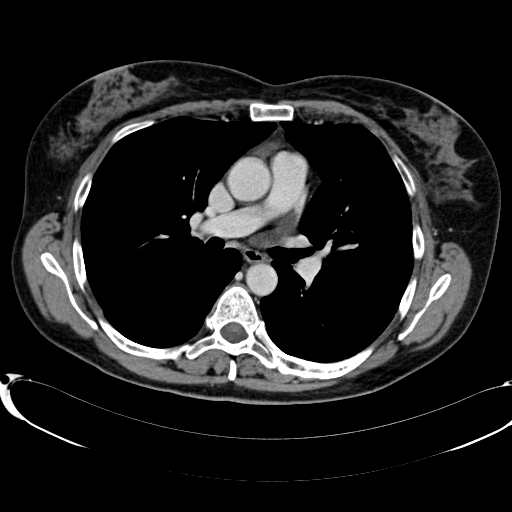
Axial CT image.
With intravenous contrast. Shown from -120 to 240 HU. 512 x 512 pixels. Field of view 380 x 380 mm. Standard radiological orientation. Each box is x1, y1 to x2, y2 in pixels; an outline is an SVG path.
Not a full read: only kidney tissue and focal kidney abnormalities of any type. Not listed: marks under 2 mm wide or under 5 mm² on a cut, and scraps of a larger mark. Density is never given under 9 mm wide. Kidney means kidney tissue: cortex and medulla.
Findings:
This slice is roughly 17 cm above the level of the kidneys and shows no kidney.